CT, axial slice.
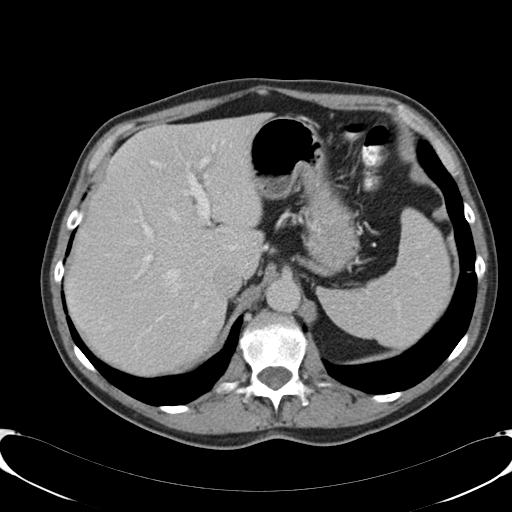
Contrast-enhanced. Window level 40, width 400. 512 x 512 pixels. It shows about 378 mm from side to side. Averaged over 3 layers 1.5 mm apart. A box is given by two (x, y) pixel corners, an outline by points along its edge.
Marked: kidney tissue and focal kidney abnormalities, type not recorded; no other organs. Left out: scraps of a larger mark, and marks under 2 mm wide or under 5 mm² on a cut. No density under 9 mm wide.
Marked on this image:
No kidney is on this slice, which lies less than 3 cm above the level of the kidney.